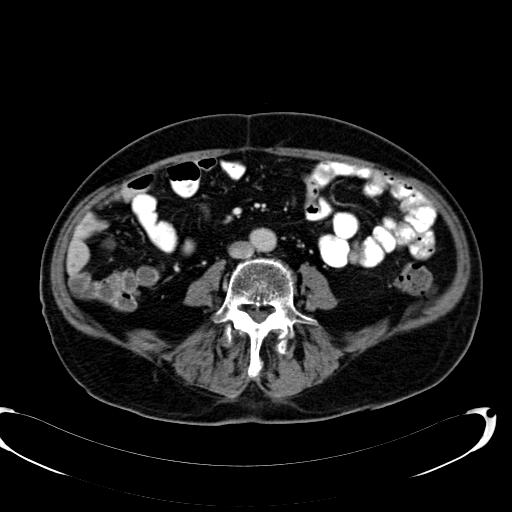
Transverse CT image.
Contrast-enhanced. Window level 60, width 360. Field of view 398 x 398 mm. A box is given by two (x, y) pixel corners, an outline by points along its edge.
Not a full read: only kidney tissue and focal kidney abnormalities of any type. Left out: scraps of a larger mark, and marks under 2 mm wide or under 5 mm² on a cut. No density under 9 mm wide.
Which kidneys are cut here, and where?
The slice lies below the level of the kidneys, by roughly 3 cm; no kidney tissue is cut.
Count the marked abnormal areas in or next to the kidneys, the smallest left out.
None.